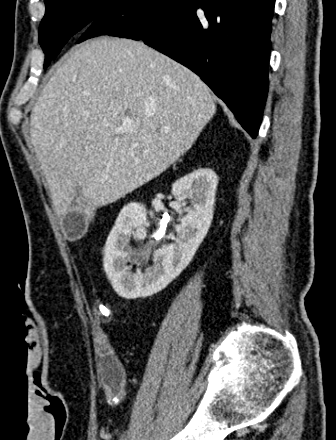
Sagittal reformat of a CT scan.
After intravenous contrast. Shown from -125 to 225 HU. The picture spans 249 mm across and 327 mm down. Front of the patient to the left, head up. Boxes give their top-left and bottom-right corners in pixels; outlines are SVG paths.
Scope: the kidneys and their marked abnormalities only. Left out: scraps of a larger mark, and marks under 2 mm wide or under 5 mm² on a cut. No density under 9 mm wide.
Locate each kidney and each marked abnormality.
Right kidney tissue: outline M197 168H211L213 170L217 177V189L216 195L214 197L213 215L209 229L195 251L191 261L186 266V268L174 280L170 282L168 286L155 295L136 299H125L121 297L113 289L103 264L105 244L108 239L109 233L116 222L117 217L124 206L128 203H140L143 206L145 210L144 218L139 225V229L136 231L129 242V246L133 250V256L129 264L133 271H134L137 268H141L144 271L154 262L155 251L163 250L170 244V242L177 232V226L181 222V218L186 214L183 211H181V203H183L184 201L182 199L175 198L173 195V184L177 180Z.
The right kidney shows no marked focal abnormality here.